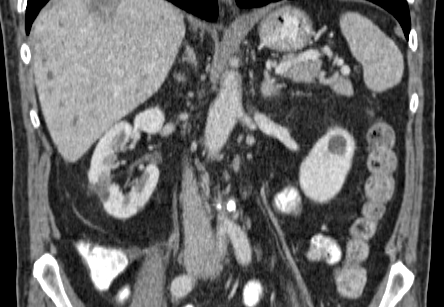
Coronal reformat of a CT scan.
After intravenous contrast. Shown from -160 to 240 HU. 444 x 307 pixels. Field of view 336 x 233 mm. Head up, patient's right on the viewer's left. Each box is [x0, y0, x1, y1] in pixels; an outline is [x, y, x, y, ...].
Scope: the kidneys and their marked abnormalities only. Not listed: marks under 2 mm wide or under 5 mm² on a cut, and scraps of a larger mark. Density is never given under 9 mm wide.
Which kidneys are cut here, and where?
Right kidney tissue: outline [157, 108, 161, 109, 164, 113, 164, 125, 161, 128, 161, 131, 156, 135, 148, 135, 141, 129, 137, 129, 134, 131, 132, 136, 124, 146, 123, 150, 116, 154, 115, 166, 111, 171, 111, 181, 114, 182, 121, 190, 125, 193, 131, 189, 134, 183, 140, 177, 143, 167, 154, 162, 159, 171, 157, 184, 144, 206, 131, 218, 128, 218, 126, 220, 113, 218, 103, 206, 103, 202, 108, 198, 110, 194, 109, 186, 103, 182, 98, 182, 95, 185, 95, 191, 90, 188, 89, 170, 95, 147, 99, 139, 102, 137, 102, 135, 116, 123, 121, 123, 123, 121, 132, 123, 135, 120, 136, 115, 142, 113, 145, 109]. Left kidney tissue: outline [328, 127, 343, 127, 350, 131, 355, 139, 357, 148, 353, 155, 353, 162, 351, 164, 349, 174, 346, 177, 346, 180, 337, 196, 332, 198, 329, 202, 325, 204, 314, 204, 304, 196, 300, 187, 298, 186, 298, 173, 300, 171, 301, 162, 307, 157, 318, 139, 324, 135].
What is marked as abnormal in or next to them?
The right kidney has an abnormality of 1.6 x 1.1 cm, lateral lower pole, at [93, 181, 111, 203]; average density 25 HU, darker than the nearby kidney tissue (about 145 HU).
1.7 x 1.3 cm abnormality of the left kidney, at [328, 134, 348, 157]; mean about 20 HU, hypodense to the adjacent parenchyma (145 HU).